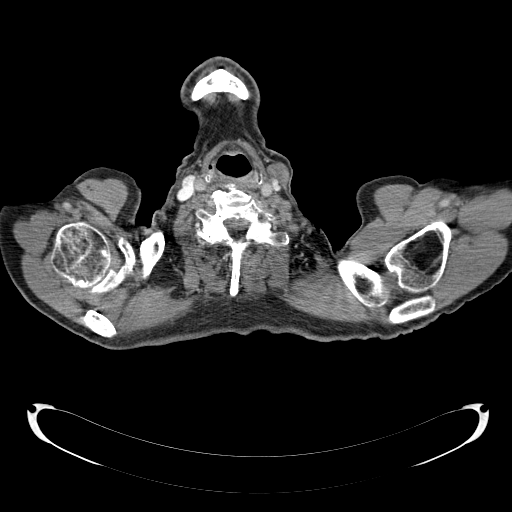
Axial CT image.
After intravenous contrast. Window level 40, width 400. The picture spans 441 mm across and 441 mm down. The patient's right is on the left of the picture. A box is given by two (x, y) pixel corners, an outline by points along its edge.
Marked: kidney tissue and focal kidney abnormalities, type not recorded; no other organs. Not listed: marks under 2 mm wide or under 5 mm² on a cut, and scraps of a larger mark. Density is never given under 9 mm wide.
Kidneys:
This slice is roughly 29 cm above the level of the kidneys and shows no kidney.